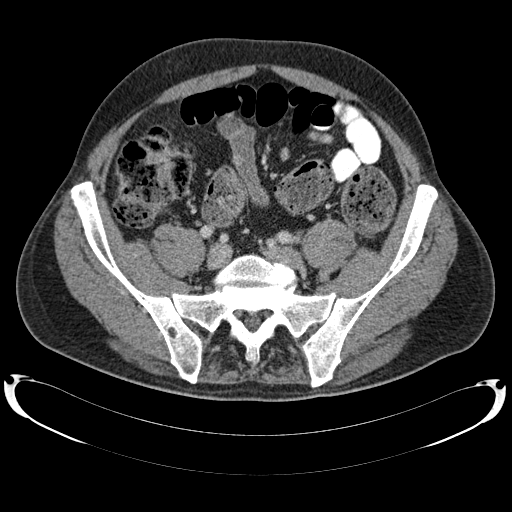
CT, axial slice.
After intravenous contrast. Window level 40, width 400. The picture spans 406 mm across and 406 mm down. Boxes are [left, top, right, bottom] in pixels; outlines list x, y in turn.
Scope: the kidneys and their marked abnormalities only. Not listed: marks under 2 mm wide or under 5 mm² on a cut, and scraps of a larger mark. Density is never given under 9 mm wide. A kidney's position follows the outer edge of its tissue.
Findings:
This slice is about 7 cm below the level of the kidneys and shows no kidney.